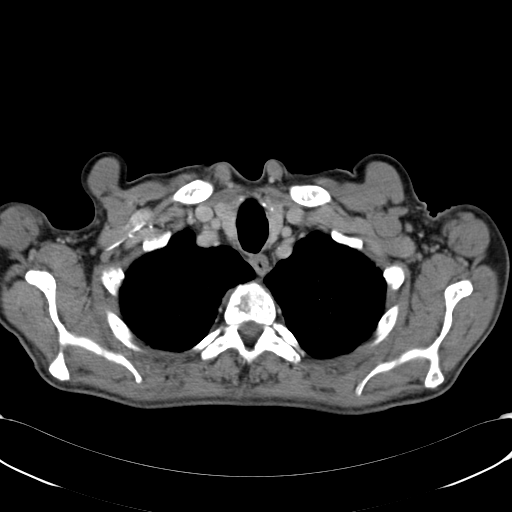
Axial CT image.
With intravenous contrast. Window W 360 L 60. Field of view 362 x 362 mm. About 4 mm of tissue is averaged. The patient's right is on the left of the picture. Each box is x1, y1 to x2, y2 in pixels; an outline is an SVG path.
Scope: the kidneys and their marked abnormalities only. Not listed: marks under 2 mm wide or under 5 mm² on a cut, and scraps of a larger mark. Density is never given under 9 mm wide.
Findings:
This slice is about 27 cm above the level of the kidneys and shows no kidney.